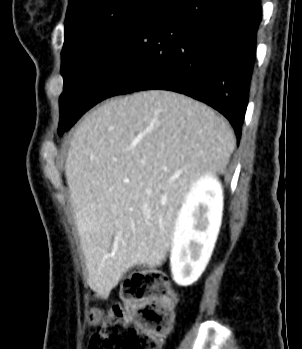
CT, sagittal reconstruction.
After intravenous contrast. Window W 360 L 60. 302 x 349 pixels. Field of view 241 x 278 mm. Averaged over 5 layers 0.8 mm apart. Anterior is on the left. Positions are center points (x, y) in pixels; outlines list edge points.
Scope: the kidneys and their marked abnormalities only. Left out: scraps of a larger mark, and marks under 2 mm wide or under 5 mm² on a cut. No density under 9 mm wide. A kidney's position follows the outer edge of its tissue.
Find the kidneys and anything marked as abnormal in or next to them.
Right kidney tissue: outline (201, 176) (213, 176) (217, 178) (221, 185) (224, 193) (222, 203) (223, 213) (221, 216) (221, 226) (216, 237) (215, 246) (209, 264) (203, 273) (195, 283) (188, 286) (180, 286) (174, 281) (171, 269) (173, 234) (181, 210) (180, 206) (187, 192).
No lesion is recorded in the right kidney on this cut.